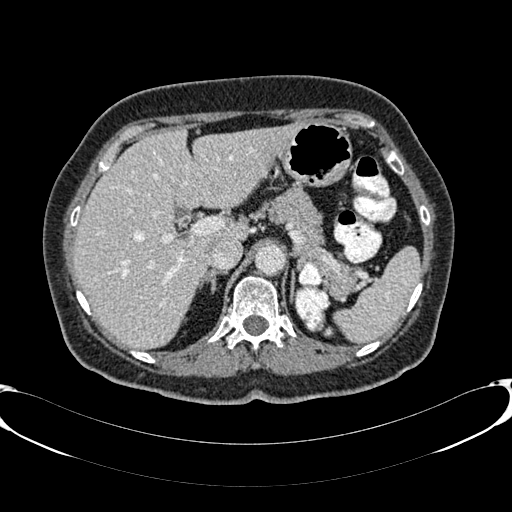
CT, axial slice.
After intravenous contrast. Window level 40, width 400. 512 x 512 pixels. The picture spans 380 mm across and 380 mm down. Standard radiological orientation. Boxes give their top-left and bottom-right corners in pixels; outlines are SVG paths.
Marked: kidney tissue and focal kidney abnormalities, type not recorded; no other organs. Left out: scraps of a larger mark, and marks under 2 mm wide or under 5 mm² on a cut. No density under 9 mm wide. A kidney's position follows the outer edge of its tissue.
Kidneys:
No kidney is on this slice, which lies less than 3 cm above the level of the kidney.